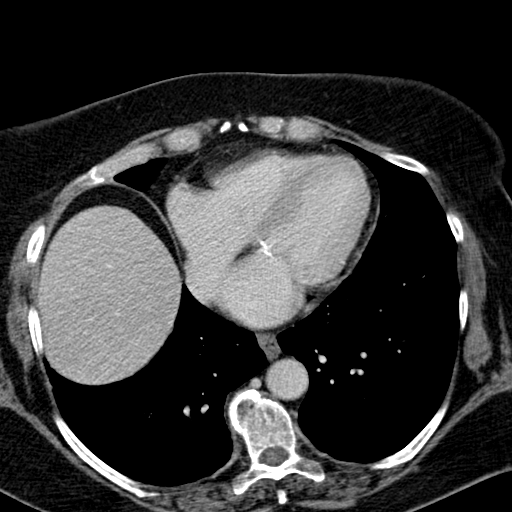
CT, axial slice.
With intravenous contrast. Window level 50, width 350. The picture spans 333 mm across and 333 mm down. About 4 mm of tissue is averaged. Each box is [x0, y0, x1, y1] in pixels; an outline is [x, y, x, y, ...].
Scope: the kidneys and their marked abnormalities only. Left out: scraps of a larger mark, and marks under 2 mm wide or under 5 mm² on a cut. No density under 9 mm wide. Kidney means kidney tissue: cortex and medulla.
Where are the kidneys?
This slice is about 8 cm above the level of the kidneys and shows no kidney.
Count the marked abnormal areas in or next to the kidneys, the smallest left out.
None.